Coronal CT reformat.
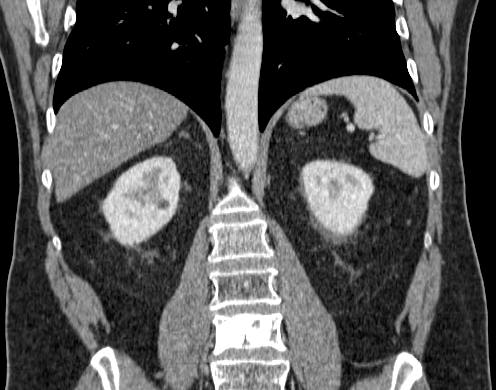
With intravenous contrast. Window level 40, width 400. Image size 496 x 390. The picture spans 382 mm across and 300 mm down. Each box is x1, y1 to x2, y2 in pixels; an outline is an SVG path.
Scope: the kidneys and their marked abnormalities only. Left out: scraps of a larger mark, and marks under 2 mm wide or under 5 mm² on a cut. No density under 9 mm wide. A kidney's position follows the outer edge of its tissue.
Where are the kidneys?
Right kidney x1=102 y1=154 x2=183 y2=248. Left kidney x1=299 y1=158 x2=375 y2=238.
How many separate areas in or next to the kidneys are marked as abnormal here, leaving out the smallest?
One.
10 x 9 mm abnormality of the right kidney, medial part, at x1=155 y1=196 x2=171 y2=210; mean about 15 HU, hypodense to the adjacent parenchyma (150 HU).
The left kidney shows no marked abnormality here.